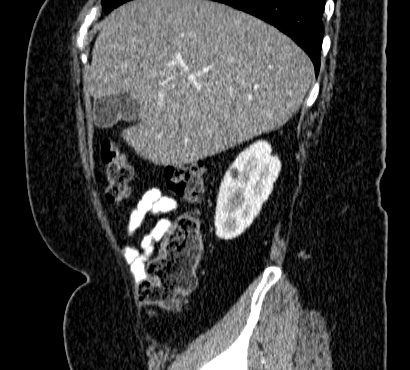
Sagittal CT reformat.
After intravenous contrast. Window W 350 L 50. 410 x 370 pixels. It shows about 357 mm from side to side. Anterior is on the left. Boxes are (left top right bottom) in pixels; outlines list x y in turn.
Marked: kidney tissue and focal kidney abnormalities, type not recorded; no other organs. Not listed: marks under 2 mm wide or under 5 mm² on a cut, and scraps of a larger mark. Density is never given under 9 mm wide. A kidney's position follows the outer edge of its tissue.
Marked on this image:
Right kidney tissue: outline (256 141 266 141 270 143 272 148 272 154 278 155 281 162 279 176 274 182 274 186 270 196 259 209 259 212 253 222 234 238 219 238 216 231 215 219 217 211 218 193 221 183 229 170 229 174 232 176 233 179 238 178 238 170 230 168 237 155 239 155 244 148 247 148 249 145 252 145).
Abnormality of the right kidney, anterior middle third, 11 by 9 mm, at (228 168 239 180).